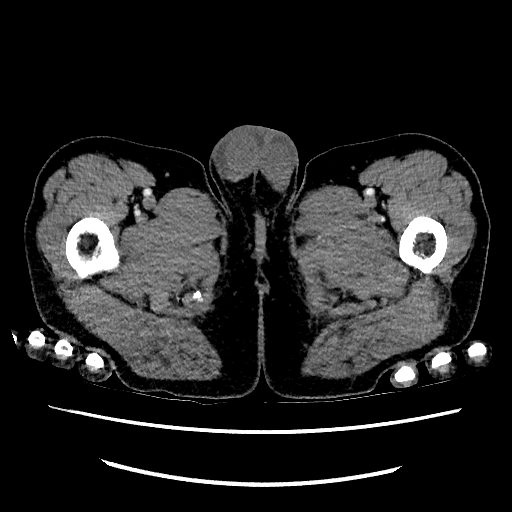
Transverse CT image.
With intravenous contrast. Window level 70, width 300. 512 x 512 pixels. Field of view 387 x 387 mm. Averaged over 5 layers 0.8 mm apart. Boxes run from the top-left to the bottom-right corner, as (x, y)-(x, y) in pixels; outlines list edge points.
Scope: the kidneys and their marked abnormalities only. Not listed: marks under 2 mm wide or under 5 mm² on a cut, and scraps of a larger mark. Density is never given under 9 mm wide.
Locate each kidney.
The slice lies below the level of the kidney, by roughly 26 cm; no kidney tissue is cut.
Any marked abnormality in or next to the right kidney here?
No.
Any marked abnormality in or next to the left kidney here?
No.